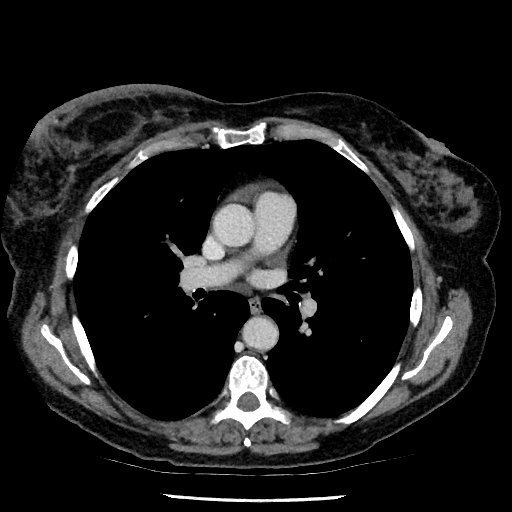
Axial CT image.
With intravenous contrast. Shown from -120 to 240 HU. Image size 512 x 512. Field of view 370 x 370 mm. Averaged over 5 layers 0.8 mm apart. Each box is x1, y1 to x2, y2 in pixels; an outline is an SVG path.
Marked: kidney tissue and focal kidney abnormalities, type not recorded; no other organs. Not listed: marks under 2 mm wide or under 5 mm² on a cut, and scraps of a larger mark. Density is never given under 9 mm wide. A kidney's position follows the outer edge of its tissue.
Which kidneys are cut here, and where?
The slice lies above the level of the kidneys, by about 14 cm; no kidney tissue is cut.
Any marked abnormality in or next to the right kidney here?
No.
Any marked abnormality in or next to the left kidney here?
No.